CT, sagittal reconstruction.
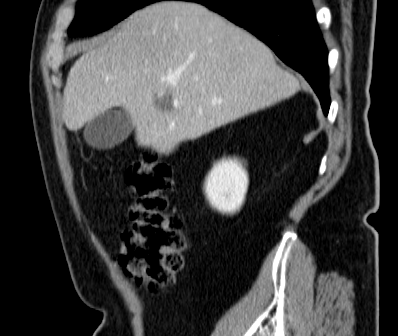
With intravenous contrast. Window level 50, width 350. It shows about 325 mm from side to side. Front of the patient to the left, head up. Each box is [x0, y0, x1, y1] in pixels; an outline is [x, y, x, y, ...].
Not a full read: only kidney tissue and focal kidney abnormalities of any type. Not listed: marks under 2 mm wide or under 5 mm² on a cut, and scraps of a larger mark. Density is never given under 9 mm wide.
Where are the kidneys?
The right renal parenchyma is at [202, 158, 250, 215].
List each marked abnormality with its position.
No focal lesion is recorded in the right kidney on this cut.